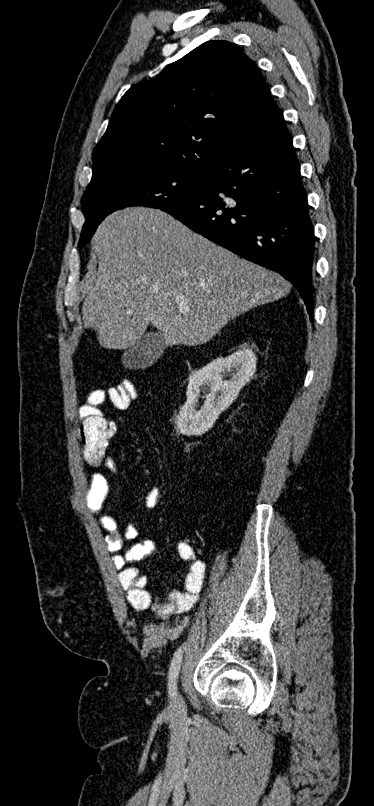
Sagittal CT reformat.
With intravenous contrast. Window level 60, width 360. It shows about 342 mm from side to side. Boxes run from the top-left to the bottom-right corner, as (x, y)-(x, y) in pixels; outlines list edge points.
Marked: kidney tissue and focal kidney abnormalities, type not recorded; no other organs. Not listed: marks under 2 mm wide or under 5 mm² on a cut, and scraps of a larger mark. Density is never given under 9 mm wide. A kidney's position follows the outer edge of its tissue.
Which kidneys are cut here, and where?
Right kidney tissue: outline (240, 350) (250, 350) (255, 355) (256, 369) (250, 381) (242, 389) (235, 401) (216, 419) (213, 427) (210, 430) (204, 434) (196, 436) (181, 434) (176, 429) (176, 418) (179, 410) (187, 399) (188, 378) (193, 373) (201, 370) (210, 362) (219, 358) (228, 357).
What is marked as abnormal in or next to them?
No focal abnormality is marked in the right kidney on this image.